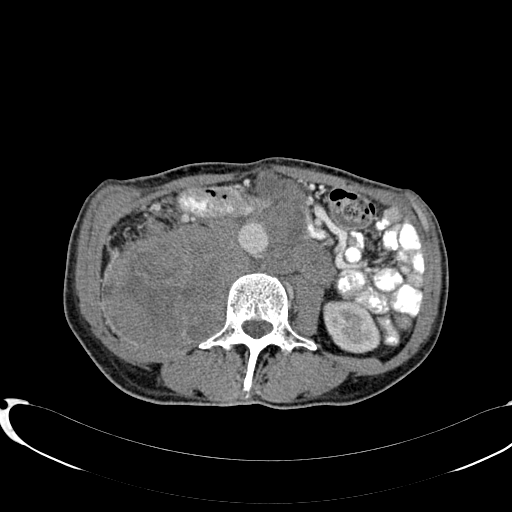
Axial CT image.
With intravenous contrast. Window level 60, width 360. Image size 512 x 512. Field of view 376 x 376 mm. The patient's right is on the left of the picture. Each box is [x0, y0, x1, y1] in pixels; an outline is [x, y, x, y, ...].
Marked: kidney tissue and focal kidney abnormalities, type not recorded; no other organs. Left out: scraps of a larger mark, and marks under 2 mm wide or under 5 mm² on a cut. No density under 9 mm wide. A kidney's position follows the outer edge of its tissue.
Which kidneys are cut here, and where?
No right kidney on this image. Left kidney [322, 301, 381, 354], at the level of its lower third.
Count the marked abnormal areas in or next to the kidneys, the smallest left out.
None.
The left kidney shows no marked focal lesion here.